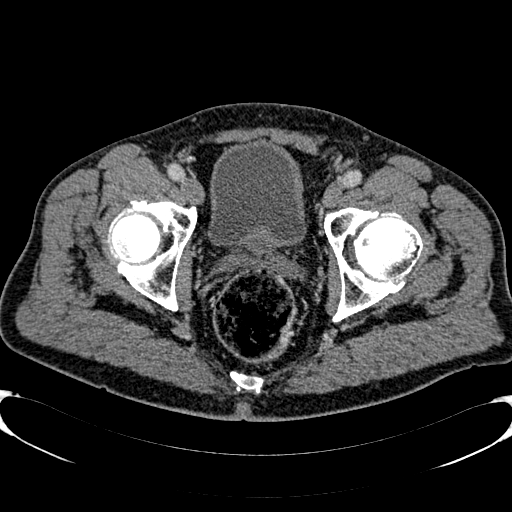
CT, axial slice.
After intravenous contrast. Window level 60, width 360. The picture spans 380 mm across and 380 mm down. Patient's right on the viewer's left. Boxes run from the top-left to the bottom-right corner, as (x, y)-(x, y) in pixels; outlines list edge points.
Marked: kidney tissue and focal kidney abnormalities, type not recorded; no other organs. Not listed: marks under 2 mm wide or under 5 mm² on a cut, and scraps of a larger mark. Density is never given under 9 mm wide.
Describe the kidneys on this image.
No kidney is on this slice, which lies roughly 15 cm below the level of the kidneys.